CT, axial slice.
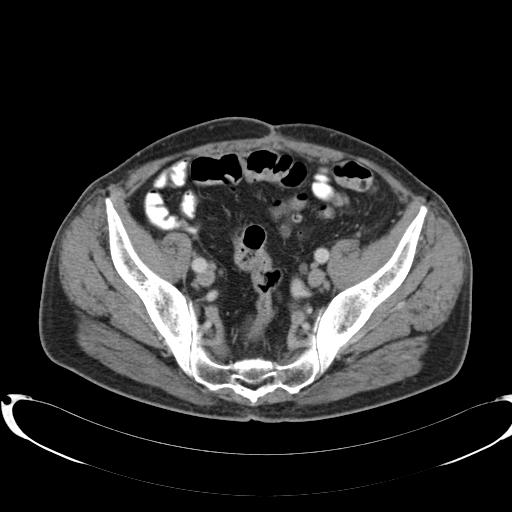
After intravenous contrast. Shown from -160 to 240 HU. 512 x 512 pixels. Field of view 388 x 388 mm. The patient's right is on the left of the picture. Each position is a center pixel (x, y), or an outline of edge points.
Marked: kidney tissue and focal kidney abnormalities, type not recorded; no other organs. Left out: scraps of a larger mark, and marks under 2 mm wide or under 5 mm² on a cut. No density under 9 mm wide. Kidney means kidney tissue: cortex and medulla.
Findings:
The slice lies below the level of the kidneys, by roughly 9 cm; no kidney tissue is cut.